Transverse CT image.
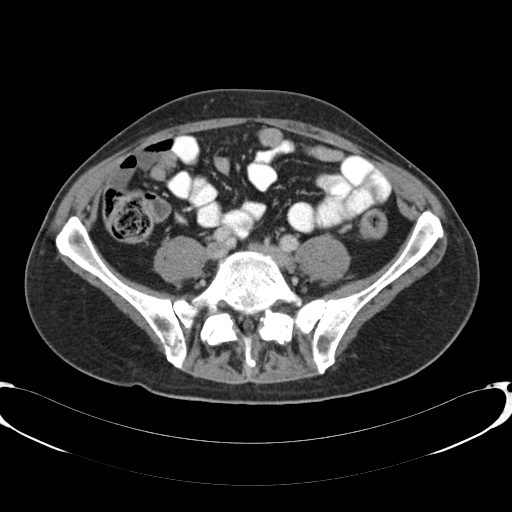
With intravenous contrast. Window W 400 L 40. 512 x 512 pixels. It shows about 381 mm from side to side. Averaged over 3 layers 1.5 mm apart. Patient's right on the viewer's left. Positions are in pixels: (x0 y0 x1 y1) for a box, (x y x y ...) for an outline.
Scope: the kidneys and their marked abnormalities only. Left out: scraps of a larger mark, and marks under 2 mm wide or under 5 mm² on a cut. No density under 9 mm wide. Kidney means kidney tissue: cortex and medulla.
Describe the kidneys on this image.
No kidney is on this slice, which lies about 7 cm below the level of the kidneys.